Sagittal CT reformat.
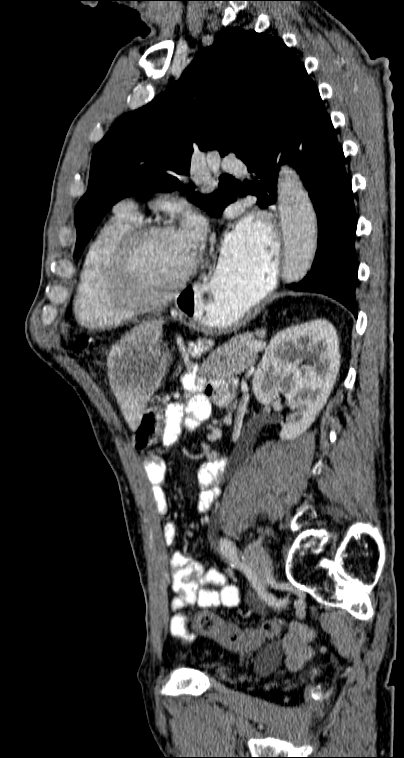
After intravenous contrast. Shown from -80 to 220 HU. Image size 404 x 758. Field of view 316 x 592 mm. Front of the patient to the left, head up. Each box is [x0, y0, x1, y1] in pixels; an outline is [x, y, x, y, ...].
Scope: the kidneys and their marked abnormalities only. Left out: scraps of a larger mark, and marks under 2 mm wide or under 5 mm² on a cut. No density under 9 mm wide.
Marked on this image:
Left kidney tissue: [251, 319, 342, 440].
No focal abnormality is marked in the left kidney on this image.